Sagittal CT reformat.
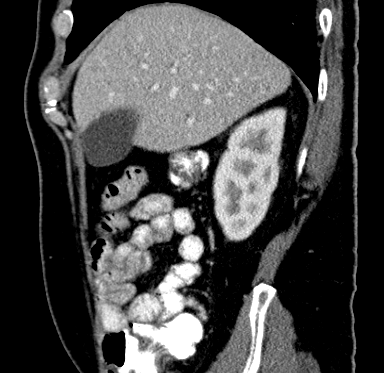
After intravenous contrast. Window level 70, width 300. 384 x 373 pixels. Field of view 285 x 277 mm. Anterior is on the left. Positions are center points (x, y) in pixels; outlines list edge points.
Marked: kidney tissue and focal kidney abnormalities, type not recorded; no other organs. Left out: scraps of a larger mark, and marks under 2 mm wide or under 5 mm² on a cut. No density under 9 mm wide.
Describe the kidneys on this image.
Right kidney tissue: outline (272, 108) (283, 109) (285, 111) (284, 115) (286, 118) (283, 124) (283, 137) (281, 151) (278, 160) (279, 170) (277, 182) (271, 193) (270, 200) (263, 218) (248, 236) (238, 240) (231, 239) (228, 237) (222, 223) (216, 215) (217, 209) (214, 187) (216, 184) (215, 178) (217, 171) (222, 162) (224, 153) (229, 149) (228, 143) (230, 137) (241, 124) (247, 119) (265, 114).
No lesion is recorded in the right kidney on this cut.